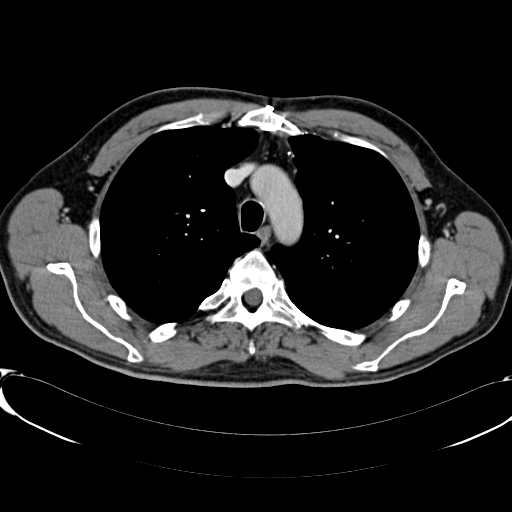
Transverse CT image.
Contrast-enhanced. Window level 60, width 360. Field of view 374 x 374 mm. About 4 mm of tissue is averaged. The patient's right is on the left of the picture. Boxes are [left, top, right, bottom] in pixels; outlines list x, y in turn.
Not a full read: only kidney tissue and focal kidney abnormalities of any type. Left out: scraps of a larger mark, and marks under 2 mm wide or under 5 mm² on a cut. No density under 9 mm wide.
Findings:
This slice is about 19 cm above the level of the kidneys and shows no kidney.